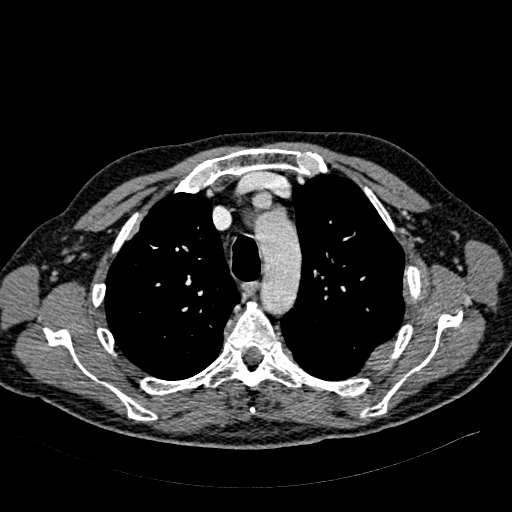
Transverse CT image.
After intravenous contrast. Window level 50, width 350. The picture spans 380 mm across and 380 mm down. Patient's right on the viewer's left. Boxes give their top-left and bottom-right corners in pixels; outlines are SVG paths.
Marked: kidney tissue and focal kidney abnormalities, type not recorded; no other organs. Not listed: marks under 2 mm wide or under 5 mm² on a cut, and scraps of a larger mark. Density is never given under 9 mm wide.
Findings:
This slice is about 21 cm above the level of the kidneys and shows no kidney.